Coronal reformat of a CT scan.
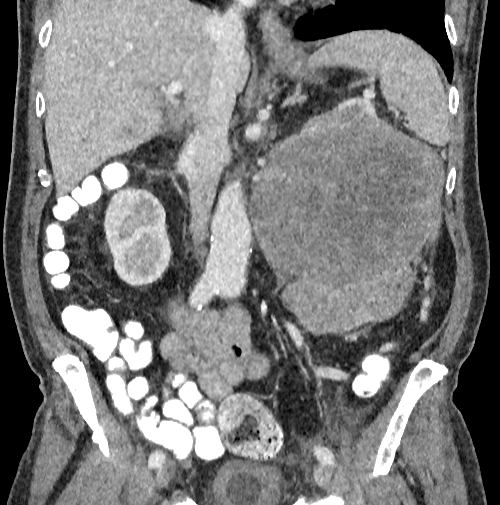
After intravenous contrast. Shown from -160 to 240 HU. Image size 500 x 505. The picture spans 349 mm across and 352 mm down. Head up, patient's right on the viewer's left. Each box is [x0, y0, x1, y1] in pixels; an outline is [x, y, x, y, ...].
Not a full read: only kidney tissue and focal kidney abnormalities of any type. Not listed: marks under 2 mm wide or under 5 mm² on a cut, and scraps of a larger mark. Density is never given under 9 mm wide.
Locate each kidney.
Right kidney tissue: [103, 185, 172, 290]. Left kidney tissue: in two parts, [296, 110, 326, 137] and outline [355, 98, 362, 98, 370, 101, 373, 106, 376, 108, 377, 113, 381, 118, 380, 119, 365, 118, 365, 116, 363, 114, 332, 113, 330, 110, 334, 109, 340, 102, 345, 101, 348, 99, 354, 99].
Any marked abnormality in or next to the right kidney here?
Yes. Right renal lesion, at [104, 241, 112, 253]; only its edge is cut here.
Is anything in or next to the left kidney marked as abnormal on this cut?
Yes. Lesion of the left kidney, 158 x 133 mm, outline [326, 112, 363, 113, 366, 115, 367, 118, 377, 118, 384, 120, 401, 133, 412, 138, 418, 139, 429, 146, 437, 153, 442, 164, 443, 191, 441, 200, 441, 228, 439, 234, 434, 243, 431, 245, 426, 245, 422, 248, 422, 254, 419, 257, 419, 261, 411, 261, 409, 263, 412, 268, 413, 287, 408, 298, 404, 302, 400, 310, 392, 318, 386, 321, 367, 323, 356, 329, 349, 329, 339, 332, 328, 332, 315, 335, 304, 327, 295, 318, 284, 300, 286, 292, 295, 284, 295, 280, 291, 277, 284, 277, 279, 274, 274, 269, 271, 268, 271, 266, 264, 257, 257, 237, 252, 199, 253, 193, 255, 191, 257, 182, 263, 170, 263, 166, 268, 154, 275, 149, 278, 144, 282, 143, 289, 138, 296, 135, 304, 135, 308, 132, 316, 131, 318, 130, 314, 128, 314, 122, 318, 119, 318, 116, 321, 116]; mean about 55 HU, darker than the nearby kidney tissue (about 100 HU).